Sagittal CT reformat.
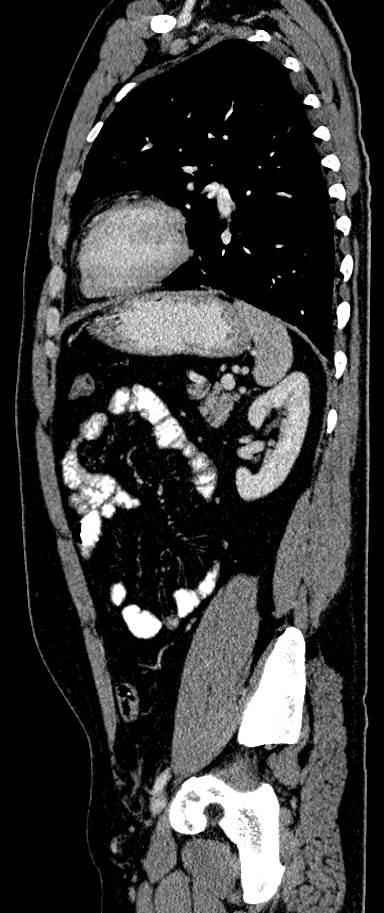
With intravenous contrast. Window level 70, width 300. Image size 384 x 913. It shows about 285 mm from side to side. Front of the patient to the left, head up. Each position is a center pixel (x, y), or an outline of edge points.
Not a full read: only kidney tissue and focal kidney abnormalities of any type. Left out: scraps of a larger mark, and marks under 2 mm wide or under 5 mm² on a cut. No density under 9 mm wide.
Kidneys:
Left kidney tissue: outline (295, 372) (304, 374) (309, 383) (309, 417) (307, 420) (306, 431) (302, 441) (301, 448) (289, 473) (276, 489) (264, 496) (260, 496) (257, 499) (245, 499) (240, 494) (236, 485) (237, 473) (240, 469) (246, 469) (253, 473) (256, 473) (261, 469) (264, 462) (276, 446) (286, 417) (286, 415) (281, 409) (275, 409) (266, 417) (260, 427) (257, 428) (249, 421) (250, 408) (252, 404) (260, 396) (267, 393) (273, 387).
The left kidney shows no marked abnormality here.